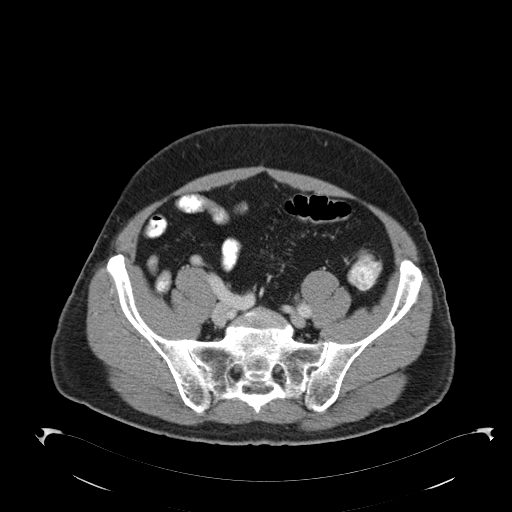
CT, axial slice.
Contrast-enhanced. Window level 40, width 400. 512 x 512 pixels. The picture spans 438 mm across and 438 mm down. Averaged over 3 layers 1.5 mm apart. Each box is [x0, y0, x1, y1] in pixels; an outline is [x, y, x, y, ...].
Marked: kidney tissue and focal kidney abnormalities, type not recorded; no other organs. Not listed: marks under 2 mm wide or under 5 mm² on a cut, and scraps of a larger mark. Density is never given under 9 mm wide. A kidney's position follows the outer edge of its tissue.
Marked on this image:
This slice is roughly 7 cm below the level of the kidneys and shows no kidney.